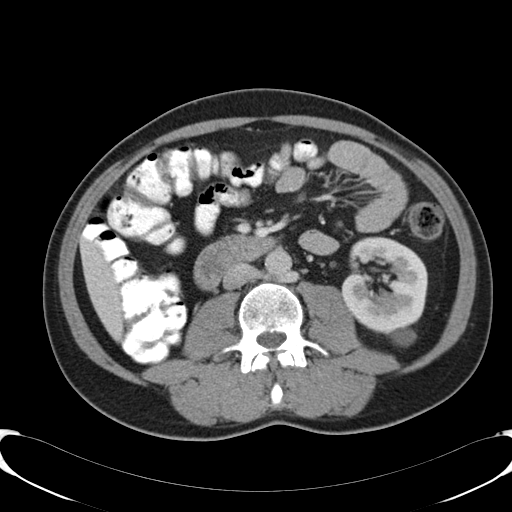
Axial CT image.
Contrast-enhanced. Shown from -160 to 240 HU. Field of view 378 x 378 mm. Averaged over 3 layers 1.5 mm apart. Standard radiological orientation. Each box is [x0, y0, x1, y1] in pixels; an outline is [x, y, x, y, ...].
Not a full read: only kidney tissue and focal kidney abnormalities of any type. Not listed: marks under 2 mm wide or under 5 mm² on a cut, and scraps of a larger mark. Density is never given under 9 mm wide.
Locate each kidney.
The right kidney is absent. Left kidney [340, 236, 429, 335].
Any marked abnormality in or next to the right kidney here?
No.
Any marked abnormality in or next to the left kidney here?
Yes. The left kidney has a focal lesion of 19 x 14 mm, posterior part, at [390, 328, 418, 348]; attenuation near 15 HU, close to water in density.